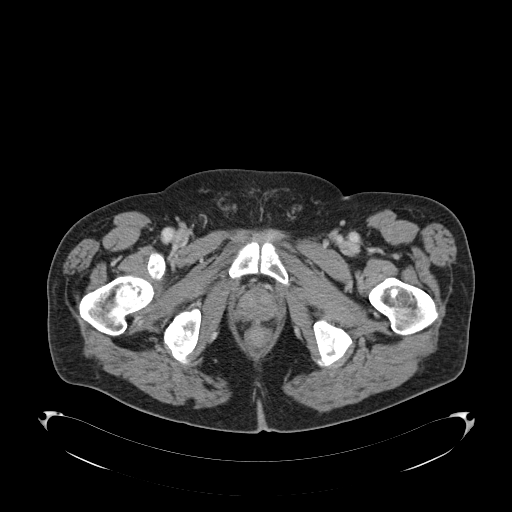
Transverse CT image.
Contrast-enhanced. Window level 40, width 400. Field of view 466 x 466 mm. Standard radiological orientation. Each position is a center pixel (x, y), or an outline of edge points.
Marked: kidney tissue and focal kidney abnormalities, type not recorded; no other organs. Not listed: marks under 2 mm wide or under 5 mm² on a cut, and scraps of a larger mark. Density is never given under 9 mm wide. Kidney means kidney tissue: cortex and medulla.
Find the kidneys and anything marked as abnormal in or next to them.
The slice lies below the level of the kidneys, by roughly 24 cm; no kidney tissue is cut.